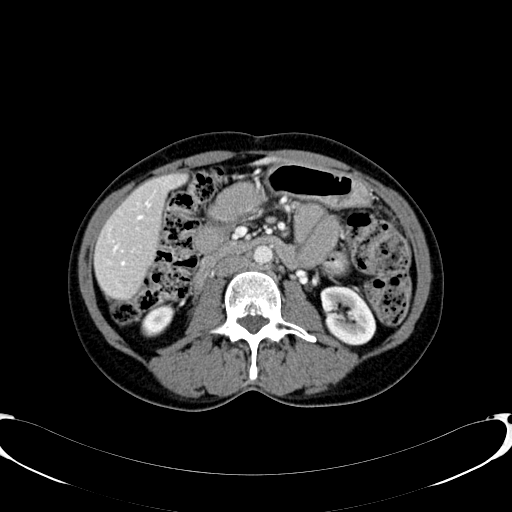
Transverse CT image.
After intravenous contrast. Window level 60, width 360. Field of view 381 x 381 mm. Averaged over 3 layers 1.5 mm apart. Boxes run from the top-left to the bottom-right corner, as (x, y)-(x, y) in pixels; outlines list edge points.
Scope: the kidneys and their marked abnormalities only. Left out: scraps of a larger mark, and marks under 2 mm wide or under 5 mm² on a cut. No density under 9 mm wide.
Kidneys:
Right kidney (140, 303)-(175, 338), at the level of its lower pole. Left kidney tissue: (318, 284)-(378, 347).
No focal abnormality is recorded in either kidney on this cut.